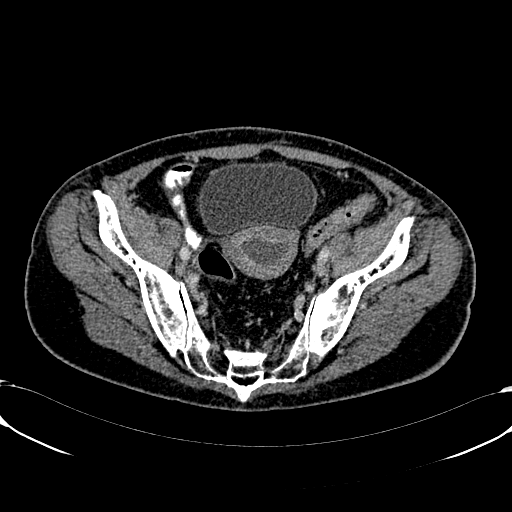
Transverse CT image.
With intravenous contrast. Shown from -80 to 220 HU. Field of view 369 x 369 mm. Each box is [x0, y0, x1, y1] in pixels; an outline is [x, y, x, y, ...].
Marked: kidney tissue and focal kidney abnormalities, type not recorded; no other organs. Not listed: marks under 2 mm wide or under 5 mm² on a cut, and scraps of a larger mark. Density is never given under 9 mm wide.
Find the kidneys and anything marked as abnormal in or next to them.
The slice lies below the level of the kidneys, by about 10 cm; no kidney tissue is cut.